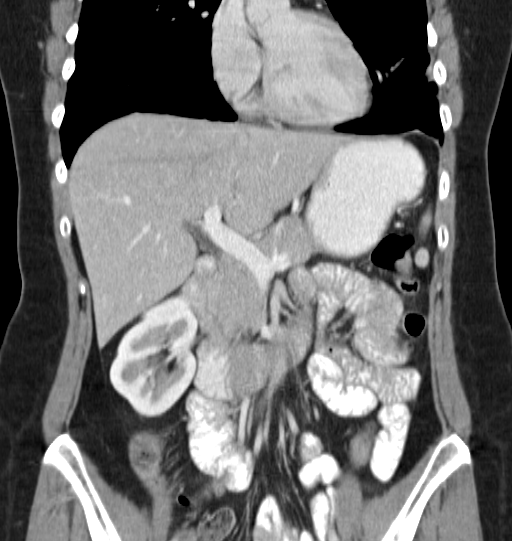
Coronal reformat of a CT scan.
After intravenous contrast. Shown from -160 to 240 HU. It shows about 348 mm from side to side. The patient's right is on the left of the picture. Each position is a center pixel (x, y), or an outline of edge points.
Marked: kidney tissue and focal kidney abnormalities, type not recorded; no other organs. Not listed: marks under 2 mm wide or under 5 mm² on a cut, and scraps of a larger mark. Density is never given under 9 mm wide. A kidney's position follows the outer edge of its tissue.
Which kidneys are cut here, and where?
Right kidney tissue: outline (173, 298) (181, 298) (185, 301) (189, 305) (193, 315) (197, 320) (197, 331) (195, 337) (191, 343) (184, 347) (187, 348) (192, 354) (196, 362) (196, 370) (194, 372) (192, 381) (179, 399) (170, 408) (159, 415) (146, 417) (136, 412) (130, 402) (117, 391) (110, 381) (110, 369) (117, 354) (118, 347) (124, 336) (131, 330) (135, 324) (142, 319) (148, 310) (166, 300). The left kidney is not seen on this cut.
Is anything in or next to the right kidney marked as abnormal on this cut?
No. No focal abnormality is marked in the right kidney on this image.
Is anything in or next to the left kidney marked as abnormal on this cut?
No.